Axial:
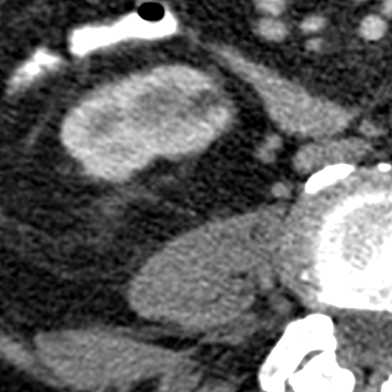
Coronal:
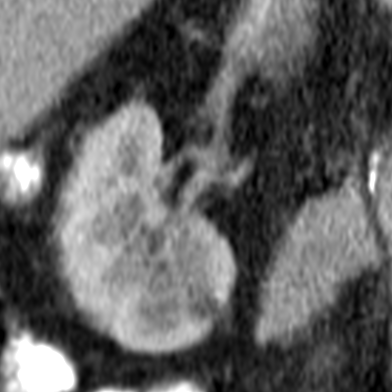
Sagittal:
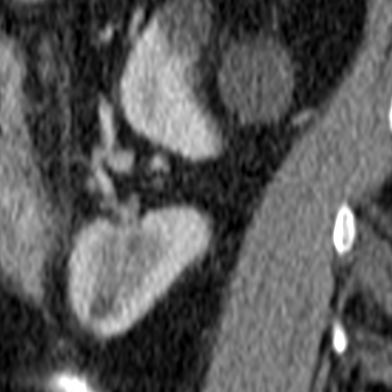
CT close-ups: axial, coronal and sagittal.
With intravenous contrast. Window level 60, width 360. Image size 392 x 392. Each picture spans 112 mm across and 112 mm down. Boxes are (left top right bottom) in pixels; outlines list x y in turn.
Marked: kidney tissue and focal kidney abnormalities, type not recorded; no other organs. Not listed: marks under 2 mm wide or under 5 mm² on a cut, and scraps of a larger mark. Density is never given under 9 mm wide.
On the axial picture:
Right kidney tissue: outline (157 66 186 66 189 69 206 69 212 75 216 85 192 97 192 109 200 117 204 117 210 109 219 108 225 98 232 104 232 119 229 125 194 157 157 160 143 171 140 171 138 176 129 182 113 182 105 177 90 176 77 160 68 156 70 150 65 148 59 139 59 120 76 106 88 103 97 94 100 94 110 84 111 78 122 77 133 72 153 72 157 70), at the level of its lower pole.
| Finding and side | Description | Size on this cut | Attenuation | Position |
|---|---|---|---|---|
| abnormality, right kidney | medial part | 10 x 8 mm | - | outline (210 86 217 86 220 89 221 93 223 95 223 102 221 104 220 108 211 109 205 117 199 117 192 110 192 96) |
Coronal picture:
The right renal parenchyma is at (54 101 239 360).
| Finding and side | Description | Size on this cut | Attenuation | Position |
|---|---|---|---|---|
| abnormality, right kidney | medial lower pole | 8 x 8 mm | - | outline (204 293 211 294 214 301 222 310 217 317 213 319 199 319 193 313 193 306 198 300 199 295) |
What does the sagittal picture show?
Right kidney tissue: in two parts, outline (176 207 201 210 210 234 204 249 190 260 170 291 158 298 139 318 116 331 95 330 72 314 70 312 70 282 73 249 84 236 98 226 133 230 150 209) and outline (156 13 160 14 161 22 173 44 202 48 203 62 198 95 216 130 216 141 213 153 210 155 188 156 169 152 162 146 153 145 137 125 128 121 122 98 128 63 136 43).
| Finding and side | Description | Size on this cut | Attenuation | Position |
|---|---|---|---|---|
| abnormality, right kidney | lower pole | 9 x 7 mm | - | outline (101 292 110 292 114 295 114 301 112 306 114 312 104 319 92 319 89 315 91 305 96 300 96 294) |
| abnormality, right kidney | cut off by the picture's edge | - | - | outline (171 0 197 0 207 14 209 33 199 46 176 46 170 42 161 24 160 15 166 4) |
| abnormality, right kidney | posterior upper pole | 29 x 22 mm | - | outline (224 35 267 35 270 37 270 44 281 46 287 53 294 69 294 86 289 93 287 106 278 123 268 125 243 124 240 122 238 114 224 102 220 79 224 75 225 63 231 51 227 42 220 37) |
Axial (190 84 225 119), coronal (191 291 224 321) and sagittal (87 290 116 321) show the same abnormality: right kidney, medial lower pole, 9 mm wide, 9 mm deep and 8 mm tall on these cuts.